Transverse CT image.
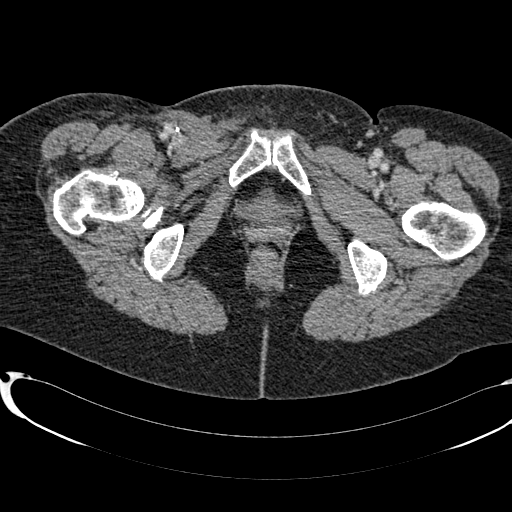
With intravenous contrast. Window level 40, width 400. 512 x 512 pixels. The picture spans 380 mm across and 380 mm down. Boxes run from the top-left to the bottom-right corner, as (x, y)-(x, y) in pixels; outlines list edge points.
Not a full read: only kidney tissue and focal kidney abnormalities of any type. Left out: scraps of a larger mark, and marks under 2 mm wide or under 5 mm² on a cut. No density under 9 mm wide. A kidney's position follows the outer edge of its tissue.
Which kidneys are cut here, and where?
No kidney is on this slice, which lies about 17 cm below the level of the kidneys.
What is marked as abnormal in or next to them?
None.